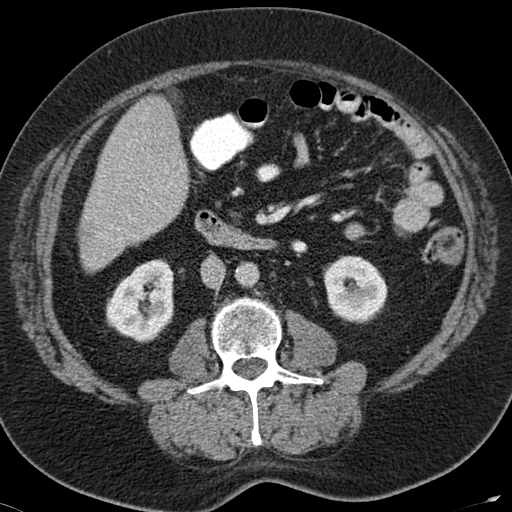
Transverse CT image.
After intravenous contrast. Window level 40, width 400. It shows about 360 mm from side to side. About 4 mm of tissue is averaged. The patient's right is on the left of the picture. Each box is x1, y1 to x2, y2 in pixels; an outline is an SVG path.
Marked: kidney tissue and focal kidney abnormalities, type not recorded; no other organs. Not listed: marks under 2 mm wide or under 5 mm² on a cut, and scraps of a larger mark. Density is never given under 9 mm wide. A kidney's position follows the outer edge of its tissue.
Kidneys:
Right kidney x1=105 y1=258 x2=176 y2=343. Left kidney x1=322 y1=254 x2=389 y2=323, at the level of its lower pole.